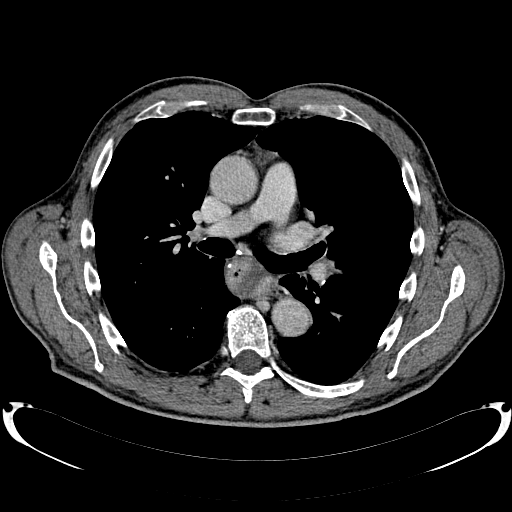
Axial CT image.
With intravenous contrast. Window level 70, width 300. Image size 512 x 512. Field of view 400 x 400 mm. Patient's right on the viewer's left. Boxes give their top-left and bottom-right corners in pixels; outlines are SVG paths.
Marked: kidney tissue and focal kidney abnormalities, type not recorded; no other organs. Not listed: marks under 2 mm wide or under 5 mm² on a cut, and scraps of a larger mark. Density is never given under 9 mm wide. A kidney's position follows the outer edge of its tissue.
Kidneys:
This slice is roughly 10 cm above the level of the kidneys and shows no kidney.